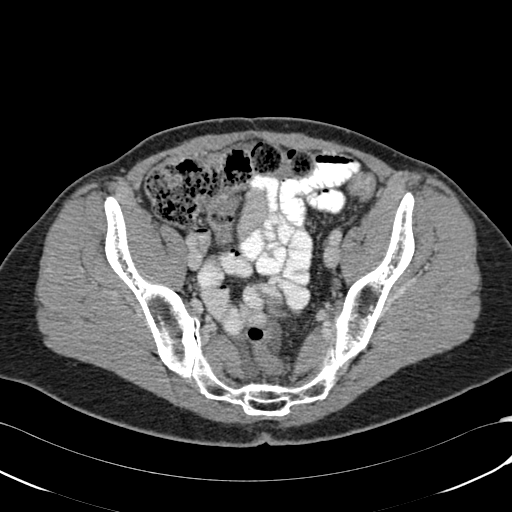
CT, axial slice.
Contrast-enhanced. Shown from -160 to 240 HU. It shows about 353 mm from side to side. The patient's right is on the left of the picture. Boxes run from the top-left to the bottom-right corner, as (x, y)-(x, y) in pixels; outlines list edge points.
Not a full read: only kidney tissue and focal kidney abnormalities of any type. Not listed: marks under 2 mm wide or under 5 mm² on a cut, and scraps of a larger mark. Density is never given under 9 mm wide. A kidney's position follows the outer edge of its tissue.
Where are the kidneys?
This slice is about 10 cm below the level of the kidneys and shows no kidney.
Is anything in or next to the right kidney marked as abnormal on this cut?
No.
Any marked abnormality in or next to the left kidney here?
No.